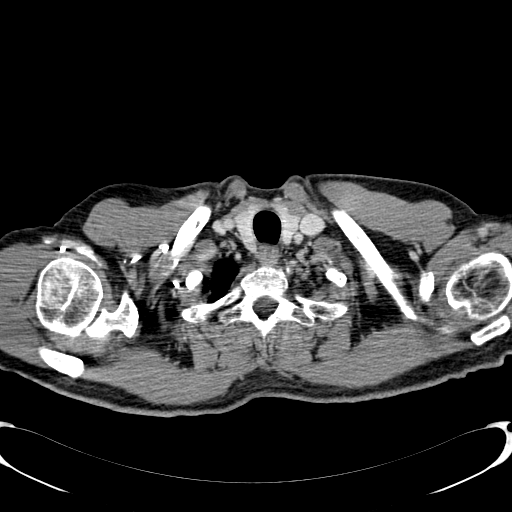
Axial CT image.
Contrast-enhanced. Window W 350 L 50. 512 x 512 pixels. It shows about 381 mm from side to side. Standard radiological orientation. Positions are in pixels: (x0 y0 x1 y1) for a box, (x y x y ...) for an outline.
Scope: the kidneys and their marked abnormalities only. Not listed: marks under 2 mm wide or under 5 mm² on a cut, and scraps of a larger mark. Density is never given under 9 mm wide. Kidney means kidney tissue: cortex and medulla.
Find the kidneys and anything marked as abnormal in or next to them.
No kidney is on this slice, which lies about 28 cm above the level of the kidneys.